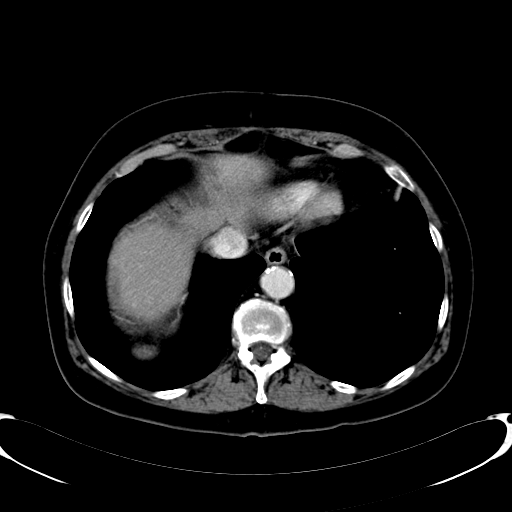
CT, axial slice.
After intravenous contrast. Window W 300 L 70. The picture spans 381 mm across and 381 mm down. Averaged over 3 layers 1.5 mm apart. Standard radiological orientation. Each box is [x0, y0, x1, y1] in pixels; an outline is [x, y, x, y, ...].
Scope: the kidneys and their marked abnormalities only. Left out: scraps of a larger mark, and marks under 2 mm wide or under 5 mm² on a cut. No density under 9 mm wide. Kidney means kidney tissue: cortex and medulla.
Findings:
The slice lies above the level of the kidney, by roughly 3 cm; no kidney tissue is cut.